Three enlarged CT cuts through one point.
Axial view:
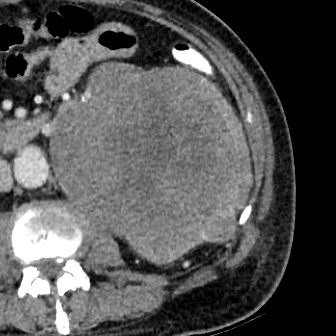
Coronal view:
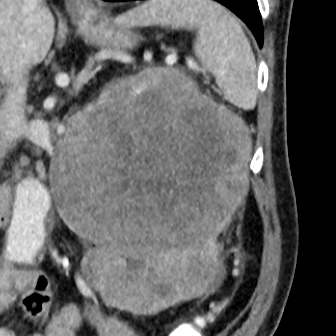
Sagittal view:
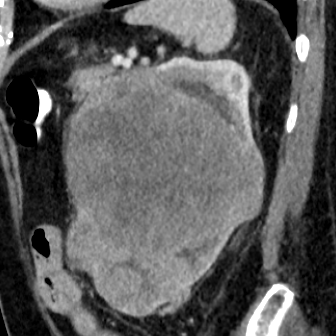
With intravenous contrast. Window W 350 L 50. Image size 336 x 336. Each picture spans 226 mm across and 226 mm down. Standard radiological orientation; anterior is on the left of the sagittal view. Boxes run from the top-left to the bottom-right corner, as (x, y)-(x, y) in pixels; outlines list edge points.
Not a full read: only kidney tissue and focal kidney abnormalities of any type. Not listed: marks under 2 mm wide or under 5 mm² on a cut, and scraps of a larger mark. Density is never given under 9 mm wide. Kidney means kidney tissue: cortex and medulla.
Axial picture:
On the left, this cut meets only the lesion; it joins the kidney tissue on other slices.
- Lesion of the left kidney, 146 by 124 mm, outline (104, 63) (118, 63) (127, 66) (142, 67) (149, 70) (193, 68) (208, 76) (224, 95) (238, 123) (245, 143) (247, 145) (247, 148) (249, 150) (250, 168) (252, 170) (253, 176) (253, 186) (249, 190) (244, 206) (239, 213) (232, 228) (232, 235) (227, 241) (221, 243) (201, 243) (191, 249) (187, 249) (182, 257) (173, 261) (173, 263) (171, 263) (170, 265) (160, 265) (147, 260) (127, 239) (120, 239) (119, 237) (115, 237) (118, 235) (112, 232) (98, 230) (80, 213) (77, 206) (68, 195) (65, 186) (59, 178) (50, 146) (50, 130) (57, 118) (60, 108) (66, 102) (77, 100) (81, 96) (89, 75) (98, 66); attenuation near 45 HU.
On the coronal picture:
No left kidney tissue is outlined on this cut, only the lesion.
- Lesion of the left kidney, 168 by 133 mm, outline (146, 66) (174, 67) (179, 69) (184, 75) (196, 81) (198, 88) (201, 92) (212, 100) (226, 105) (235, 111) (243, 122) (249, 127) (252, 140) (252, 149) (251, 159) (249, 162) (248, 194) (243, 208) (238, 215) (234, 216) (233, 220) (230, 222) (230, 225) (219, 236) (217, 240) (221, 243) (222, 247) (221, 254) (224, 270) (223, 280) (218, 286) (218, 290) (209, 296) (197, 297) (180, 301) (161, 309) (151, 315) (139, 315) (122, 308) (112, 307) (105, 302) (94, 287) (87, 283) (87, 279) (82, 271) (82, 262) (85, 251) (80, 244) (78, 237) (65, 223) (62, 216) (57, 210) (51, 180) (51, 166) (58, 140) (64, 136) (62, 134) (64, 130) (64, 119) (71, 115) (74, 115) (76, 112) (96, 101) (103, 94) (105, 89) (108, 88) (115, 80) (142, 72) (144, 70) (144, 67).
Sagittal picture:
Left kidney tissue: outline (182, 55) (188, 57) (191, 60) (200, 61) (232, 59) (236, 63) (245, 68) (251, 81) (248, 108) (252, 123) (252, 140) (247, 140) (242, 134) (239, 134) (229, 129) (227, 121) (220, 115) (215, 114) (215, 110) (211, 106) (209, 106) (205, 102) (186, 97) (186, 95) (177, 89) (169, 79) (163, 78) (154, 71) (157, 66) (167, 62) (172, 58).
- The left kidney has a lesion of 169 by 135 mm, outline (132, 66) (154, 66) (154, 70) (156, 72) (164, 78) (170, 79) (178, 89) (186, 94) (187, 97) (206, 102) (210, 106) (212, 106) (215, 109) (214, 112) (216, 114) (221, 115) (223, 118) (227, 120) (230, 129) (235, 130) (240, 134) (243, 134) (249, 140) (252, 140) (258, 145) (264, 167) (263, 196) (260, 212) (255, 215) (252, 219) (245, 220) (234, 230) (227, 240) (219, 256) (190, 289) (189, 298) (186, 301) (165, 302) (150, 315) (143, 317) (131, 316) (114, 308) (96, 290) (89, 275) (79, 267) (72, 265) (72, 262) (66, 253) (72, 226) (75, 223) (79, 212) (79, 209) (76, 207) (76, 200) (70, 189) (70, 185) (66, 174) (67, 122) (73, 116) (78, 106) (83, 101) (83, 99) (94, 87) (92, 84) (102, 77) (120, 73).
Axial (49, 62)-(254, 266), coronal (50, 65)-(253, 316) and sagittal (65, 65)-(265, 318) show the same lesion: left kidney, 136 x 136 x 169 mm (transverse x AP x craniocaudal).